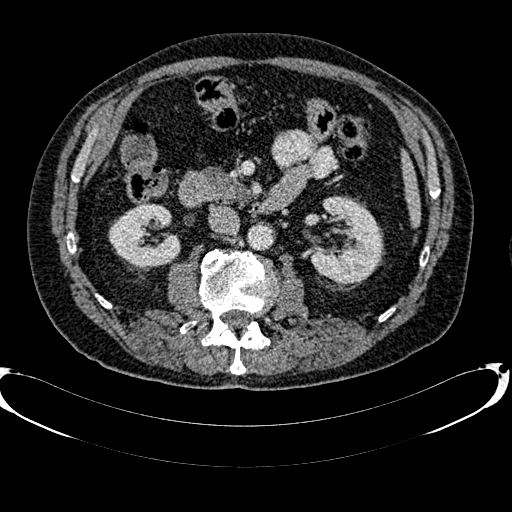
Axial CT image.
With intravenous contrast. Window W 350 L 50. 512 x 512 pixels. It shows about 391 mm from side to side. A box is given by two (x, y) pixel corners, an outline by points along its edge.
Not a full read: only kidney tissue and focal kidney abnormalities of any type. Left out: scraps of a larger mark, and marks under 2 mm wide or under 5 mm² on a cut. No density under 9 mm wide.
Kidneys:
Right kidney tissue: outline (141, 204) (162, 205) (162, 207) (169, 211) (170, 216) (172, 219) (170, 220) (170, 224) (166, 227) (161, 227) (152, 219) (143, 226) (144, 233) (143, 237) (141, 238) (143, 244) (141, 245) (144, 246) (155, 246) (165, 239) (165, 233) (173, 234) (176, 238) (179, 238) (180, 246) (177, 257) (172, 262) (165, 263) (164, 265) (141, 268) (135, 266) (133, 263) (120, 257) (113, 243) (111, 242) (110, 230) (113, 227) (113, 225) (117, 222) (120, 217) (125, 215) (128, 211) (140, 206). Left kidney tissue: outline (335, 196) (352, 200) (353, 202) (359, 204) (361, 207) (365, 208) (371, 213) (373, 218) (375, 219) (378, 231) (380, 232) (382, 240) (382, 253) (380, 262) (377, 264) (372, 274) (363, 282) (360, 283) (346, 284) (335, 282) (334, 280) (321, 275) (314, 267) (312, 262) (312, 255) (314, 253) (317, 253) (318, 251) (325, 251) (327, 254) (333, 255) (334, 257) (339, 259) (342, 256) (347, 241) (350, 242) (351, 247) (354, 247) (356, 245) (355, 239) (353, 237) (348, 237) (352, 235) (350, 226) (345, 221) (339, 220) (336, 217) (330, 215) (323, 207) (323, 200) (327, 198) (334, 198), at the level of its interpolar region.
No focal abnormality is marked in either kidney on this image.